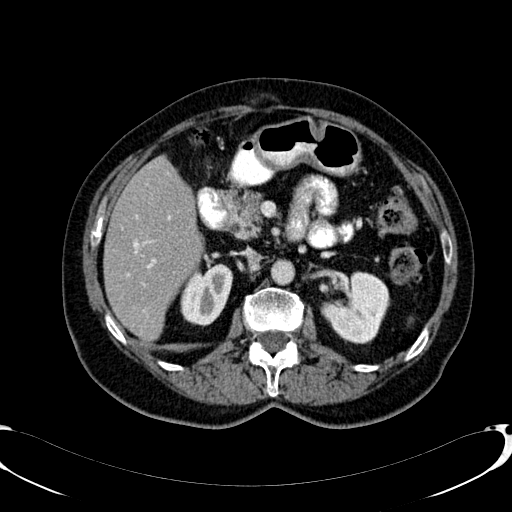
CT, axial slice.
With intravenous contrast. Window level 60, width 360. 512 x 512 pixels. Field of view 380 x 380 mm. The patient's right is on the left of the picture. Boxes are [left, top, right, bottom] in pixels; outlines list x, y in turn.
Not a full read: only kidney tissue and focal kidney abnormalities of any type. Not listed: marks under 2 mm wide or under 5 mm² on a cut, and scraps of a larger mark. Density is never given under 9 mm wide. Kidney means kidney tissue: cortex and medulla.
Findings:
Right kidney [177, 263, 235, 327]; the slice crosses its upper pole. Left kidney tissue: [320, 270, 391, 346], cut through its mid portion.
The right kidney shows no marked focal abnormality here.